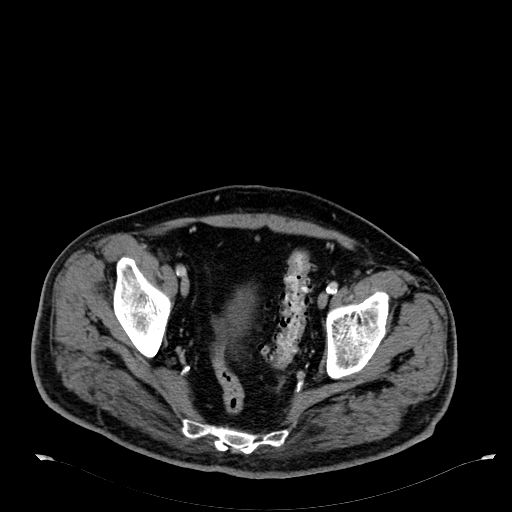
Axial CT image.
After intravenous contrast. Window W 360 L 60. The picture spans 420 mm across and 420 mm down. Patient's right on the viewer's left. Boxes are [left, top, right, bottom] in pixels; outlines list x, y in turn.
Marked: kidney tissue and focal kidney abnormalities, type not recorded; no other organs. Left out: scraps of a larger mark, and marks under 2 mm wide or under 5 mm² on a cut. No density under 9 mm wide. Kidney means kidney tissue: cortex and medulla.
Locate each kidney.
No kidney is on this slice, which lies about 15 cm below the level of the kidneys.
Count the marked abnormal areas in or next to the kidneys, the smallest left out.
None.